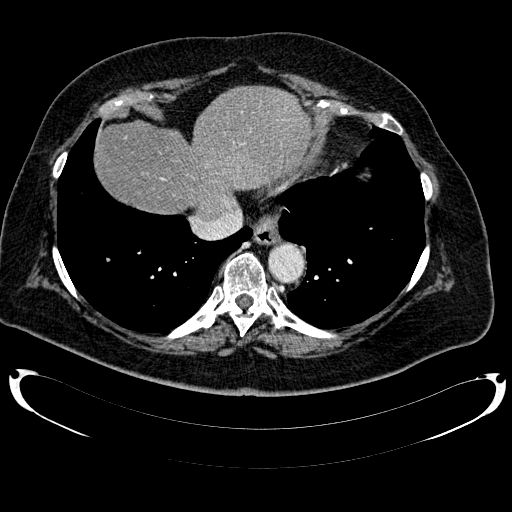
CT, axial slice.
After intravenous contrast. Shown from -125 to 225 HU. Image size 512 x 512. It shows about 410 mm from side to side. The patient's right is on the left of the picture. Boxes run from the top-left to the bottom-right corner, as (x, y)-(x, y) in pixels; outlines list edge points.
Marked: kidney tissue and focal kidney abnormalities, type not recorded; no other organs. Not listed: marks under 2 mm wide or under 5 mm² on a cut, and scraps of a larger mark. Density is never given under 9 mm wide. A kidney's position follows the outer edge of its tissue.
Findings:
No kidney is on this slice, which lies about 10 cm above the level of the kidney.